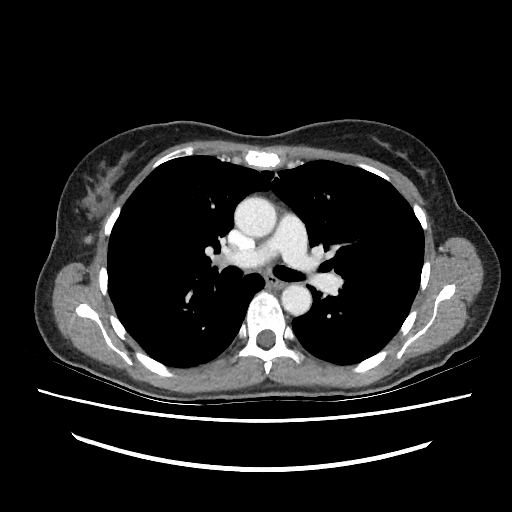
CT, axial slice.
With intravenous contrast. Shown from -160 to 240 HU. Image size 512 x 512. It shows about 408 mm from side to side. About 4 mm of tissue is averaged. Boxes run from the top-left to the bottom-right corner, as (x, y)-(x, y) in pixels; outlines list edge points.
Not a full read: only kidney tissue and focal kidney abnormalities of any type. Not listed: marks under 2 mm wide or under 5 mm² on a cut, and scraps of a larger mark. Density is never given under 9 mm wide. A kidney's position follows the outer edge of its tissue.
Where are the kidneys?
No kidney is on this slice, which lies about 15 cm above the level of the kidneys.
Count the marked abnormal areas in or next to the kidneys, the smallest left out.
None.